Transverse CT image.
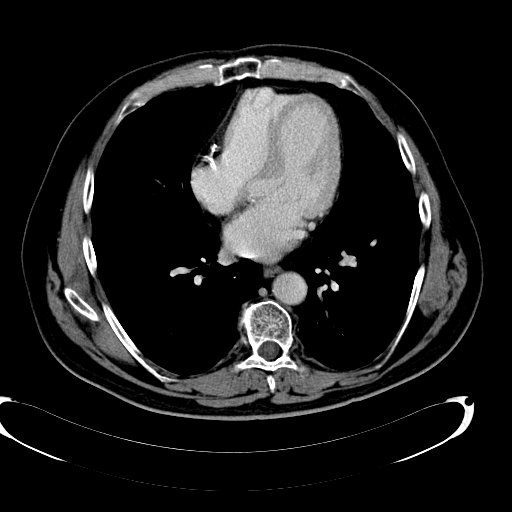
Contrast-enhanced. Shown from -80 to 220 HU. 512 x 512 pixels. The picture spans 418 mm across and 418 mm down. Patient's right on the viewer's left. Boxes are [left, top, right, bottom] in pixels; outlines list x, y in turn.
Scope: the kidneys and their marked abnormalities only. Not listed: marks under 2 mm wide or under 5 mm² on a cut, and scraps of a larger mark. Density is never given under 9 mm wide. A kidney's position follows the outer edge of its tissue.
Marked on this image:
No kidney is on this slice, which lies roughly 12 cm above the level of the kidneys.